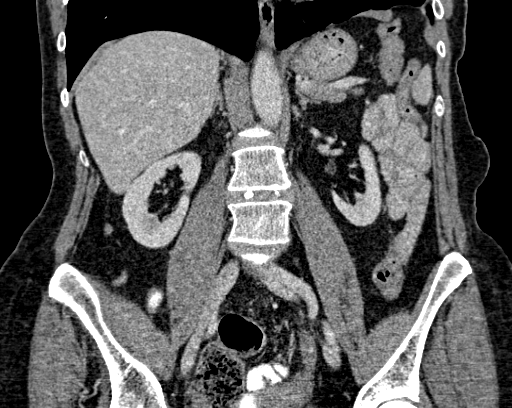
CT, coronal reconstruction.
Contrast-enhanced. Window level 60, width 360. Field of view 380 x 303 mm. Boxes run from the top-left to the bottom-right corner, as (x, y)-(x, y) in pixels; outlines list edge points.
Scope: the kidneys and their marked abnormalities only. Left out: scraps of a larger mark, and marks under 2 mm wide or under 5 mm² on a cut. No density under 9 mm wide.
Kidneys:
Right kidney tissue: (121, 149)-(203, 250). Left kidney (331, 143)-(383, 229).
No focal abnormality is marked in either kidney on this image.